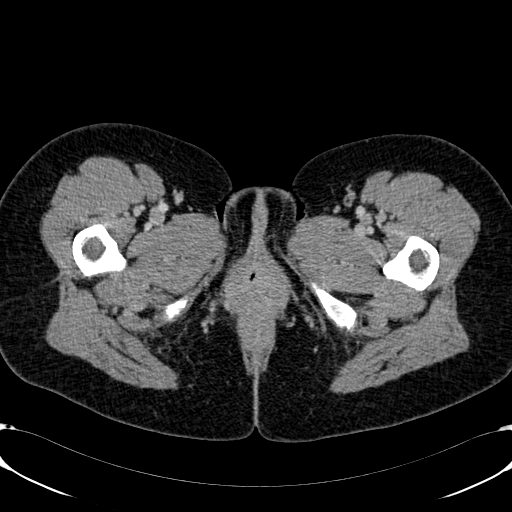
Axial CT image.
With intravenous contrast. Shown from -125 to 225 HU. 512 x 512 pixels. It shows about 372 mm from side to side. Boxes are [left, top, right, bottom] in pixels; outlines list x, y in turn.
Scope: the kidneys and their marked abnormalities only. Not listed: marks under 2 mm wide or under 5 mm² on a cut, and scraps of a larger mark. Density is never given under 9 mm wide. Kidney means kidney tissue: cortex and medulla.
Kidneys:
The slice lies below the level of the kidneys, by about 21 cm; no kidney tissue is cut.